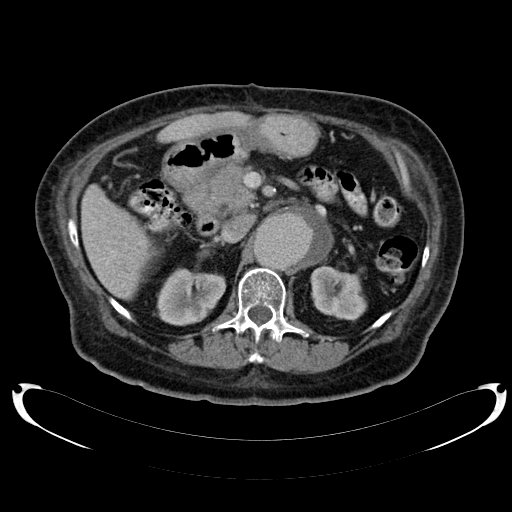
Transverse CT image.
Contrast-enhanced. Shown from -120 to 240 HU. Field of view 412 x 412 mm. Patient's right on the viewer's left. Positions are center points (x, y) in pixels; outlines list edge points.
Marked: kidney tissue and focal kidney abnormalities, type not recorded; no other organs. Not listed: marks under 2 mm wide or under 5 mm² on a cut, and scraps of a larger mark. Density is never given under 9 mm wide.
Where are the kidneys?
Right kidney tissue: outline (179, 267) (185, 268) (191, 273) (209, 273) (210, 275) (222, 277) (222, 279) (226, 282) (226, 288) (214, 308) (209, 309) (207, 311) (206, 317) (204, 319) (202, 319) (199, 322) (190, 323) (183, 326) (174, 326) (163, 321) (160, 318) (158, 299) (160, 290) (162, 289) (164, 282) (167, 280) (171, 272) (173, 272) (176, 268), cut through its upper pole. Left kidney tissue: outline (323, 266) (332, 267) (335, 270) (343, 273) (349, 273) (350, 275) (359, 276) (360, 284) (362, 285) (362, 292) (365, 300) (367, 301) (367, 309) (365, 310) (362, 316) (355, 319) (354, 321) (350, 321) (349, 319) (329, 316) (328, 314) (322, 313) (314, 306) (312, 298) (311, 276) (316, 268); the slice crosses its upper pole.
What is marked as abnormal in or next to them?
The right kidney has a focal lesion of 7 x 5 mm, posteromedial part, at center (210, 312).